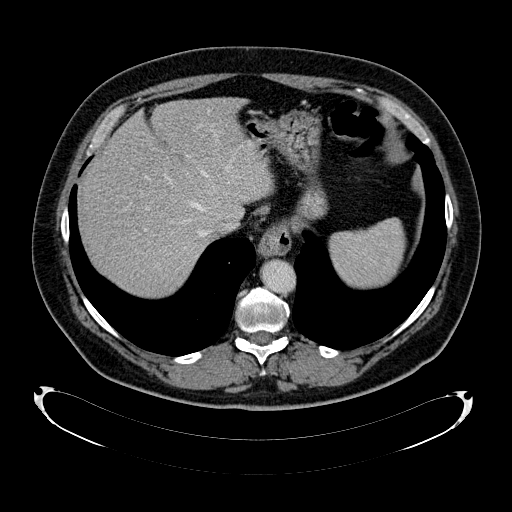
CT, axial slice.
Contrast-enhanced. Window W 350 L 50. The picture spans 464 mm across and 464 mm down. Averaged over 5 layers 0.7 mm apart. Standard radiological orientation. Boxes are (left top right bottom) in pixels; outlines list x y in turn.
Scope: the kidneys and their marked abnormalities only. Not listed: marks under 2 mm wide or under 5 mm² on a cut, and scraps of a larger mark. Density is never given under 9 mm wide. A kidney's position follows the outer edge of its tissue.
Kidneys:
This slice is about 5 cm above the level of the kidneys and shows no kidney.